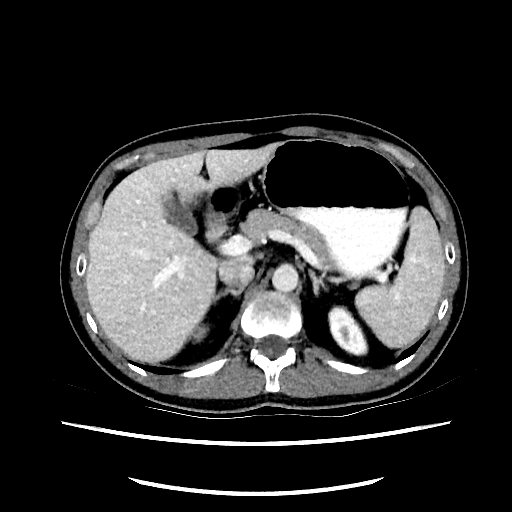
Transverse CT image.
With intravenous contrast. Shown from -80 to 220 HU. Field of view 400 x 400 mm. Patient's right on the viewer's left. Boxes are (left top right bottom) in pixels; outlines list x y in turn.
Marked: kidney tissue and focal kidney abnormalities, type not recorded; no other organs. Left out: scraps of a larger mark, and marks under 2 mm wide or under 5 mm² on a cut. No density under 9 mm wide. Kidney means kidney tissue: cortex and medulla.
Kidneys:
Right kidney tissue: (193 323 210 344). Left kidney tissue: outline (335 308 346 308 358 323 367 344 368 350 365 356 357 356 344 350 333 337 330 330 329 315 331 311), at the level of its upper third.
No focal abnormality is marked in either kidney on this image.